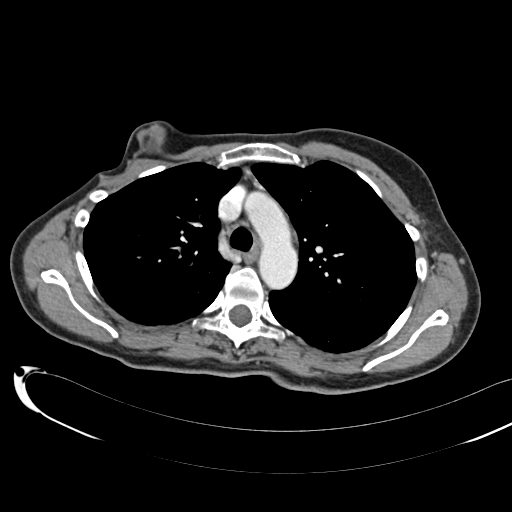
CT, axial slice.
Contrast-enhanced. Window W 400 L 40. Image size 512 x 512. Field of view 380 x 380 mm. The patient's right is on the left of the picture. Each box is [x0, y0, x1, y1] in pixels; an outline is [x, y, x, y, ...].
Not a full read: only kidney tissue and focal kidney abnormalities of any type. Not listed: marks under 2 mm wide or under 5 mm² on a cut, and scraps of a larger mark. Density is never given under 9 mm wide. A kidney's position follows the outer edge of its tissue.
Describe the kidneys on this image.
No kidney is on this slice, which lies roughly 16 cm above the level of the kidneys.